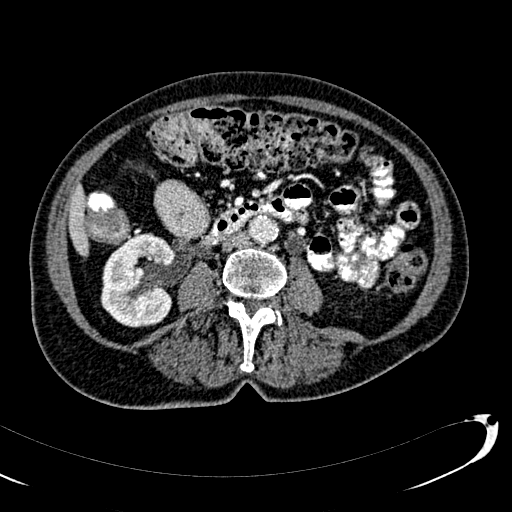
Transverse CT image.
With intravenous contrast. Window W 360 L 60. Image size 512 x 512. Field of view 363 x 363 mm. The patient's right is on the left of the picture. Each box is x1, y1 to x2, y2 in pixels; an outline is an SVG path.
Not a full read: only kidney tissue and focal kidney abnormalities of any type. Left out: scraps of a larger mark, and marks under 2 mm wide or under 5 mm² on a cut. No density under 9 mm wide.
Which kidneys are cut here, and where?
Right kidney tissue: outline M142 234L155 235L156 237L164 240L168 244V246H170V249L174 253V259L172 261V264H165L161 261H155L153 257L151 260L146 257L139 258L134 265V270L136 274L141 275V279L140 284L136 285L131 290V297L137 298L138 296L144 295L145 293L149 292L151 289L162 287L167 292L169 298L171 299V309L169 310L168 315L164 318L162 322L152 324L151 326L134 327L120 323L116 319H114L111 316V314L107 312L106 308L102 305L101 296L104 287V267L106 266L107 261L110 259L111 255L119 250L124 244H126L128 241L132 240L138 235Z, at the level of its interpolar region. The left kidney ends at about this level.
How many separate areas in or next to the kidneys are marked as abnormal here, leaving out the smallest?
None.
No focal abnormality is recorded in the right kidney on this cut.